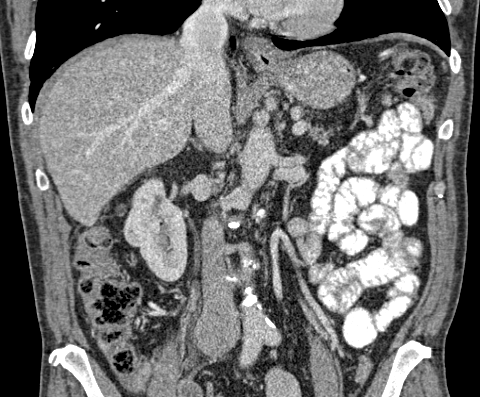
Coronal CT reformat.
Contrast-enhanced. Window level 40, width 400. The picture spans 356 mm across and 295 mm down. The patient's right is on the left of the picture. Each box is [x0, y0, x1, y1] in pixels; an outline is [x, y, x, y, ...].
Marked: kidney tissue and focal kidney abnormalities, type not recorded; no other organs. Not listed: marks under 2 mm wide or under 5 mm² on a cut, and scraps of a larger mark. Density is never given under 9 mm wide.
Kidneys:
Right kidney tissue: [122, 178, 189, 284]. No left kidney on this image.
| Finding and side | Description | Size on this cut | Attenuation | Position |
|---|---|---|---|---|
| abnormality, right kidney | lateral part | 9 x 6 mm | - | [116, 203, 127, 217] |
| abnormality, right kidney | only its edge is cut here | - | - | [129, 232, 140, 237] |
| abnormality, right kidney | only its edge is cut here | - | - | [151, 194, 164, 213] |